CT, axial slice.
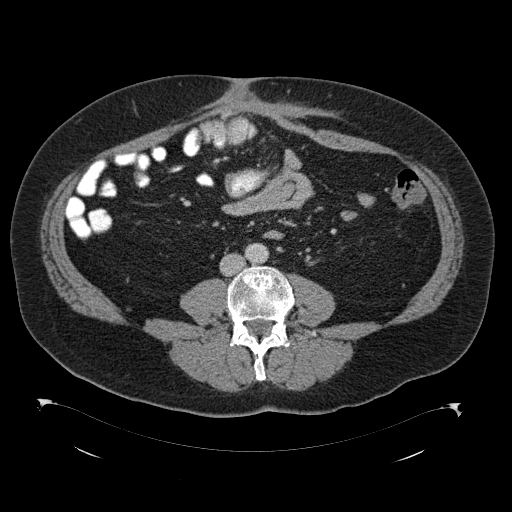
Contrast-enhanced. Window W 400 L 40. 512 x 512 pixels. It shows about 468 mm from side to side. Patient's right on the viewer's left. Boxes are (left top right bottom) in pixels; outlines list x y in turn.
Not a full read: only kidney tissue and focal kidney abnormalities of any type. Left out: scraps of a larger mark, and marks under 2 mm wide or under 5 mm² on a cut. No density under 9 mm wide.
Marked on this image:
The slice lies below the level of the kidneys, by less than 3 cm; no kidney tissue is cut.